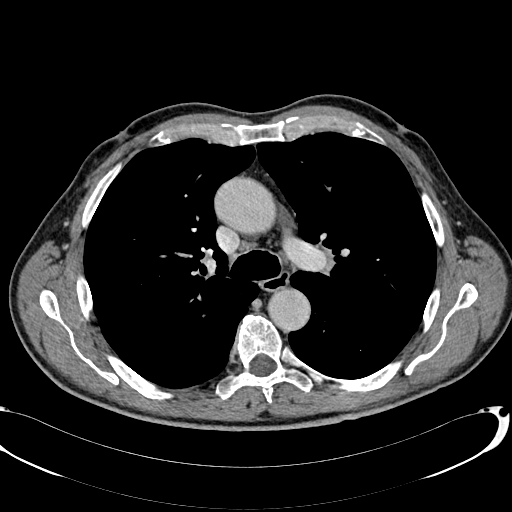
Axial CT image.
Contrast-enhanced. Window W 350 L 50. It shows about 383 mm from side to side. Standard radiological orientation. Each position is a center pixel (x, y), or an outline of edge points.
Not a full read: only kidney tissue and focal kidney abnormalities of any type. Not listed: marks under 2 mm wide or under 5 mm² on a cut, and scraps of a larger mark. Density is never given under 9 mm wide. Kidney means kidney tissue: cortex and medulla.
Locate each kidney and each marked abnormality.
The slice lies above the level of the kidneys, by about 19 cm; no kidney tissue is cut.